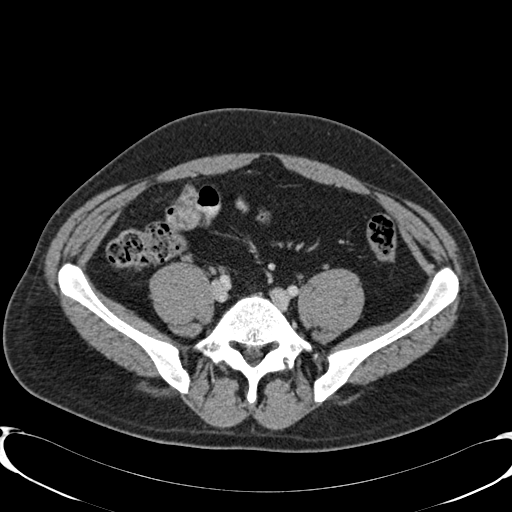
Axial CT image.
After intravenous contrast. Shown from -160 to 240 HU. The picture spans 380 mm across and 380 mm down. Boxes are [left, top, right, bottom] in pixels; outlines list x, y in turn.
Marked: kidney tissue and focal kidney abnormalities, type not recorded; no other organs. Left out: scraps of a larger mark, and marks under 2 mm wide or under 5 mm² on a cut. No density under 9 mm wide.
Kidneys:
The slice lies below the level of the kidneys, by roughly 10 cm; no kidney tissue is cut.